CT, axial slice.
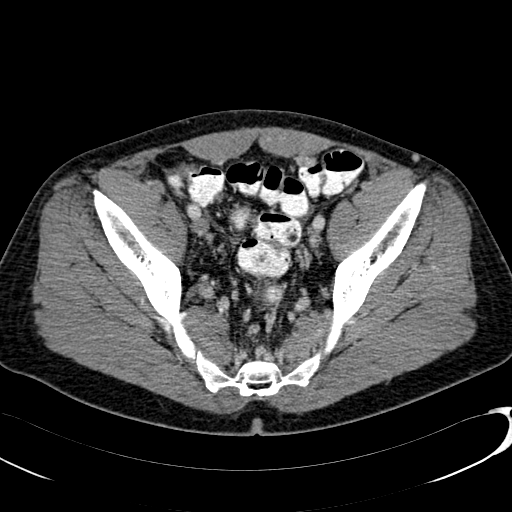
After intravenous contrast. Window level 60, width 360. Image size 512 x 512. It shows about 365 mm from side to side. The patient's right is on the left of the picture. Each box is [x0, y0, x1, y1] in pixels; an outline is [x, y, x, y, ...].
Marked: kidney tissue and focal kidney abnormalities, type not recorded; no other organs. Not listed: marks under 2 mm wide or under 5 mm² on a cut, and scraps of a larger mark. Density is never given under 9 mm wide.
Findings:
The slice lies below the level of the kidneys, by roughly 14 cm; no kidney tissue is cut.